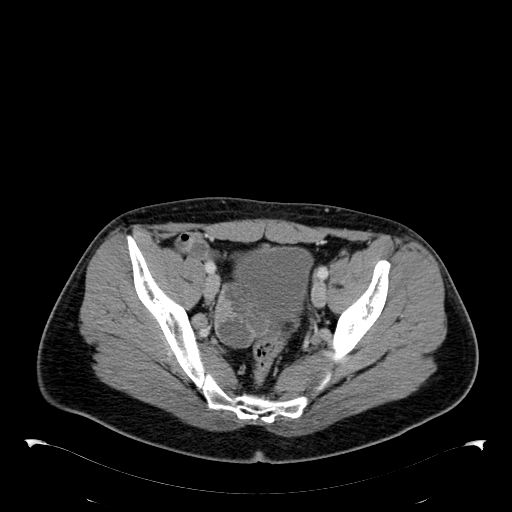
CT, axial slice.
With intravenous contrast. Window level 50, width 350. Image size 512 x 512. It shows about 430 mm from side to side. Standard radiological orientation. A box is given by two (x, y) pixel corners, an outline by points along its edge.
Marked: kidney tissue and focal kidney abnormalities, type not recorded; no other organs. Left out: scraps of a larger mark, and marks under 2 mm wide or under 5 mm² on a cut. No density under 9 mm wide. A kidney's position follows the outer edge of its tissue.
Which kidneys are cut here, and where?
The slice lies below the level of the kidneys, by about 15 cm; no kidney tissue is cut.
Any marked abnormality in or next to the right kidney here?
No.
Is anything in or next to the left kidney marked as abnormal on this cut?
No.